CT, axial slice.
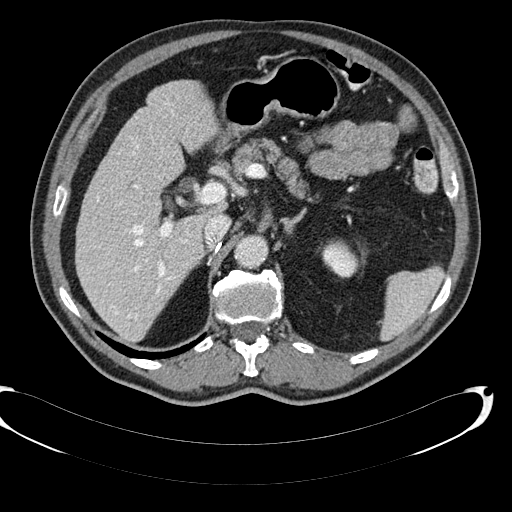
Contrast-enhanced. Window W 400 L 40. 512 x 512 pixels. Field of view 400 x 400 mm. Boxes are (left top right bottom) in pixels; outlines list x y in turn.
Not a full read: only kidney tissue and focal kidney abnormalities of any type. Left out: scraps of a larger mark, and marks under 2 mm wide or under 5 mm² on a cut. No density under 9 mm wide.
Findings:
No right kidney on this image. The left renal parenchyma is at (319 239 360 280), cut through its upper pole.
The left kidney shows no marked abnormality here.